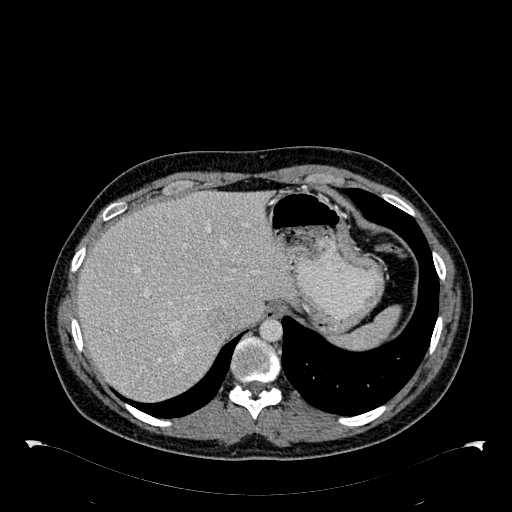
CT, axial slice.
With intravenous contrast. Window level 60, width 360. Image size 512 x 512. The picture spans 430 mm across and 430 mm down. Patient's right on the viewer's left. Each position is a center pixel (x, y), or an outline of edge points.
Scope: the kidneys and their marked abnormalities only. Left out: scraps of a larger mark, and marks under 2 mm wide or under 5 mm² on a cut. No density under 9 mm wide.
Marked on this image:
This slice is roughly 4 cm above the level of the kidneys and shows no kidney.